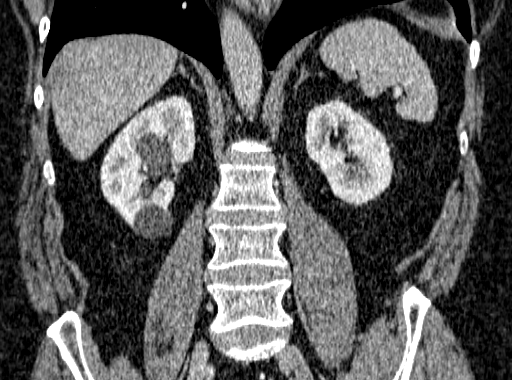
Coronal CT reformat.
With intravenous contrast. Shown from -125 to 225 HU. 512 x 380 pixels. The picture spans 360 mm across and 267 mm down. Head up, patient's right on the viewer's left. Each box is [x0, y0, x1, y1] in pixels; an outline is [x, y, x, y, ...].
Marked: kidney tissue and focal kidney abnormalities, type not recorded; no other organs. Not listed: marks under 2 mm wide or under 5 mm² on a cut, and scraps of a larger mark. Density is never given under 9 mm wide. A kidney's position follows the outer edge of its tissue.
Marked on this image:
Right kidney tissue: outline [170, 96, 182, 96, 191, 105, 191, 110, 195, 122, 195, 151, 192, 158, 186, 164, 178, 164, 174, 158, 172, 146, 167, 135, 155, 136, 151, 134, 145, 137, 140, 142, 137, 148, 137, 152, 141, 156, 141, 164, 139, 166, 138, 172, 142, 177, 141, 187, 144, 190, 145, 199, 148, 200, 154, 193, 159, 182, 165, 179, 170, 179, 174, 184, 174, 194, 167, 206, 167, 209, 159, 205, 146, 203, 137, 213, 132, 226, 127, 219, 121, 215, 116, 208, 105, 198, 105, 195, 101, 188, 102, 163, 108, 150, 117, 138, 122, 128, 133, 117, 142, 109, 146, 109, 159, 100, 164, 100]. Left kidney tissue: [304, 97, 396, 207].
- Abnormality of the right kidney, medial lower third, 28 by 27 mm, outline [144, 203, 153, 203, 155, 205, 161, 205, 171, 212, 172, 218, 171, 232, 157, 239, 149, 239, 147, 237, 142, 237, 136, 234, 133, 228, 133, 222, 136, 213]; attenuation near 5 HU, hypodense to the adjacent parenchyma (155 HU).
No focal abnormality is marked in the left kidney on this image.